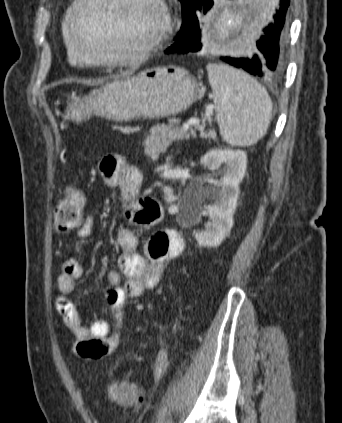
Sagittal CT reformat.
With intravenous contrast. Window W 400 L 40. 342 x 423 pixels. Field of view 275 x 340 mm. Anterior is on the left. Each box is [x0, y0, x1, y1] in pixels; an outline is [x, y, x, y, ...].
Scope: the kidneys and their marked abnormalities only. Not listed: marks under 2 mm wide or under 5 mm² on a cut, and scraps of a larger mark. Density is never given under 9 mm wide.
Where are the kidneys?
Left kidney tissue: outline [211, 149, 243, 149, 247, 156, 247, 168, 244, 179, 240, 184, 239, 201, 237, 203, 236, 211, 234, 214, 234, 223, 232, 225, 230, 233, 226, 236, 226, 238, 220, 246, 210, 249, 201, 248, 199, 246, 196, 242, 195, 233, 199, 233, 202, 231, 205, 225, 210, 222, 208, 216, 208, 207, 213, 202, 218, 192, 219, 190, 216, 185, 223, 176, 223, 173, 221, 171, 221, 168, 224, 165, 223, 164, 215, 164, 213, 168, 205, 168, 207, 165, 201, 164, 201, 157].
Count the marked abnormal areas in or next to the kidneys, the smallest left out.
None to list on this cut.